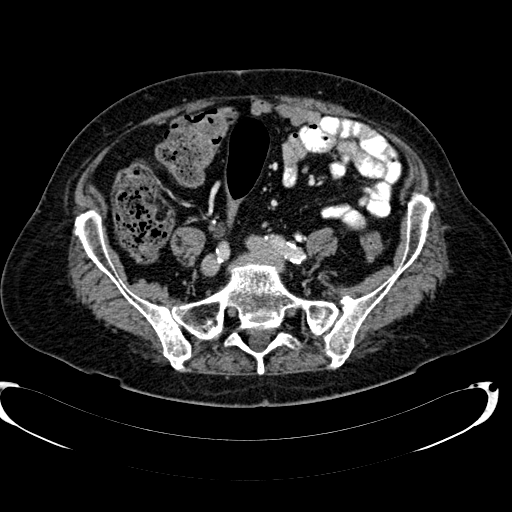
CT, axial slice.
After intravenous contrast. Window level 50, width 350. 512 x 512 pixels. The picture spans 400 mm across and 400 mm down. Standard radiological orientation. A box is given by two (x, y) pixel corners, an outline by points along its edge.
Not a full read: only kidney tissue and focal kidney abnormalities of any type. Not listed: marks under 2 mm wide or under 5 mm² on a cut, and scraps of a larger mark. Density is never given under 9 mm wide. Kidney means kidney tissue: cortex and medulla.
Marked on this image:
This slice is about 3 cm below the level of the kidneys and shows no kidney.